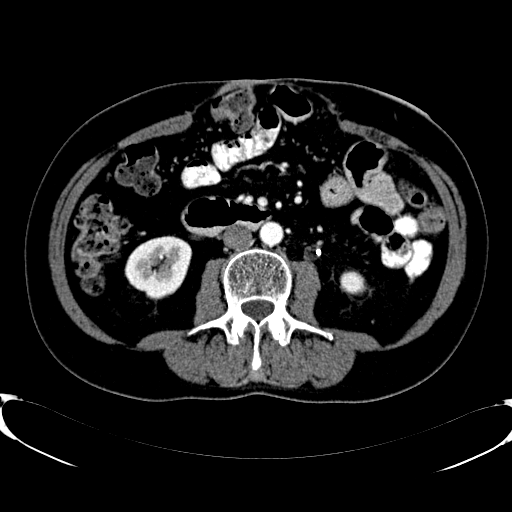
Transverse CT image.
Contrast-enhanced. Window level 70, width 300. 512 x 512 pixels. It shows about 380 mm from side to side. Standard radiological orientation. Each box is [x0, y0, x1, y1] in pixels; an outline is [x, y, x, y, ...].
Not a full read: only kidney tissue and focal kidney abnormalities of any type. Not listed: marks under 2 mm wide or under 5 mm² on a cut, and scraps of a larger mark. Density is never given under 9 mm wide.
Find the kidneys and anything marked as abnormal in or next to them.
Right kidney tissue: [125, 234, 193, 300], at the level of its lower third. Left kidney [340, 269, 367, 294], cut through its lower third.
No focal abnormality is marked in either kidney on this image.